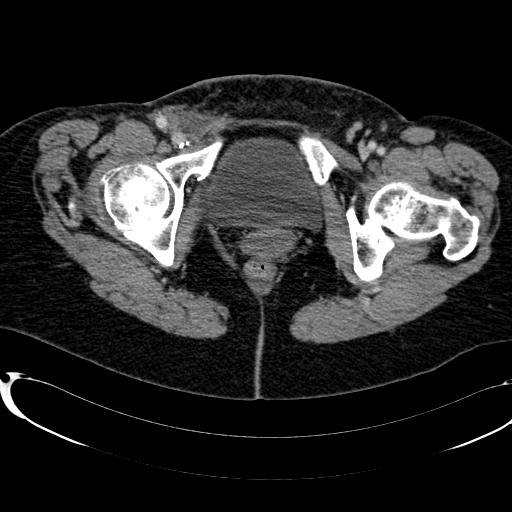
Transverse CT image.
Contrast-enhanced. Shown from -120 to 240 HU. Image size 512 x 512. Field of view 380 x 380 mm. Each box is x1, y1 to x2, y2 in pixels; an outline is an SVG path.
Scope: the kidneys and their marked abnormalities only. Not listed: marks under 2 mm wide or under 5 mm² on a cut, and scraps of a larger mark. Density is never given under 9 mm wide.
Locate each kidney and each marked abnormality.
No kidney is on this slice, which lies about 15 cm below the level of the kidneys.